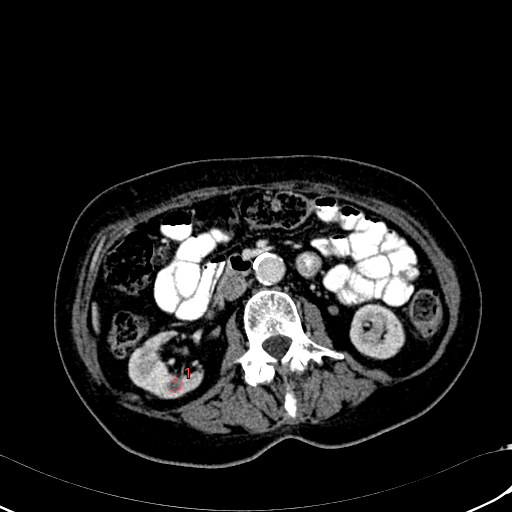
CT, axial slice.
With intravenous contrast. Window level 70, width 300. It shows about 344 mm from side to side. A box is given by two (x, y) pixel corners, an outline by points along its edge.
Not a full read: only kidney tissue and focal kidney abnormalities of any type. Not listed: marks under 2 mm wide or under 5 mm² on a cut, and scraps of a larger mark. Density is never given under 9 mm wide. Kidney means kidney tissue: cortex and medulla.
The right renal parenchyma is at (127, 329)-(206, 401). The left renal parenchyma is at (348, 302)-(407, 361); the slice crosses its lower pole.
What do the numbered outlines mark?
1. Lesion of the right kidney, posteromedial part, 8 x 6 mm.